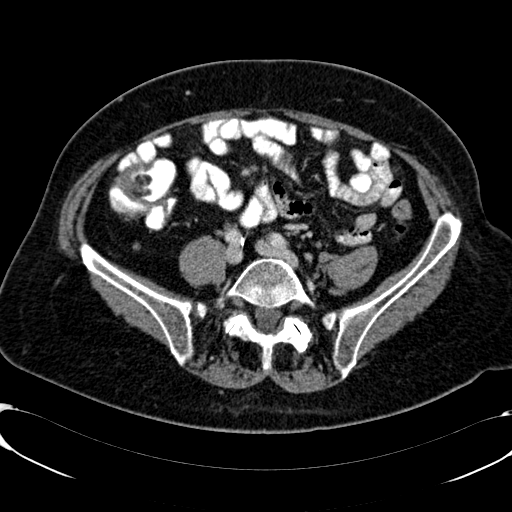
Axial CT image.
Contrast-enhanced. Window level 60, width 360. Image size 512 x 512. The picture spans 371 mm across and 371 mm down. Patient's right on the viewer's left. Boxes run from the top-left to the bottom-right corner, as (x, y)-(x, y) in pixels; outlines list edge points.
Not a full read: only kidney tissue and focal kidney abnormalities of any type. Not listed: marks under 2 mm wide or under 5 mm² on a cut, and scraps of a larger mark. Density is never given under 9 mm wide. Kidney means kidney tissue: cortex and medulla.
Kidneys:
No kidney is on this slice, which lies about 4 cm below the level of the kidneys.